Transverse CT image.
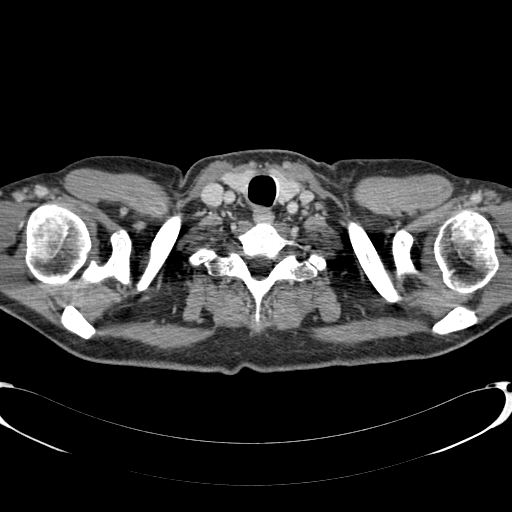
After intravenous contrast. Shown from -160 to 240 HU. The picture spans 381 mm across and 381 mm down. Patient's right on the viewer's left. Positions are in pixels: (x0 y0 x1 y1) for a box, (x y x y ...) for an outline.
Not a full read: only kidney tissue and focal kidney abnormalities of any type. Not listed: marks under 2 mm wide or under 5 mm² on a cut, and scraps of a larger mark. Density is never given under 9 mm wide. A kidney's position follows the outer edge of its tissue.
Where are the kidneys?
The slice lies above the level of the kidneys, by about 25 cm; no kidney tissue is cut.
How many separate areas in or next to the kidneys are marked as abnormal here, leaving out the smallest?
None.